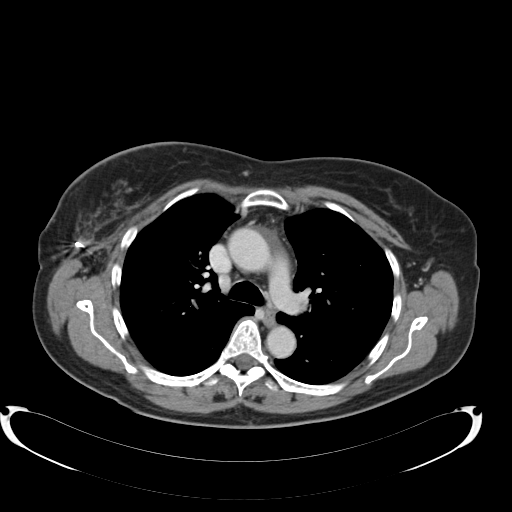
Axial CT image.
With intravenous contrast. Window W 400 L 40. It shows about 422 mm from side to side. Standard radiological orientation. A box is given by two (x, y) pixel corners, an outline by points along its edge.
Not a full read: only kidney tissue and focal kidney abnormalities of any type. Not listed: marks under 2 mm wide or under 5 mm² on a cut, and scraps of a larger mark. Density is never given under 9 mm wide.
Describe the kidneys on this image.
This slice is about 15 cm above the level of the kidneys and shows no kidney.